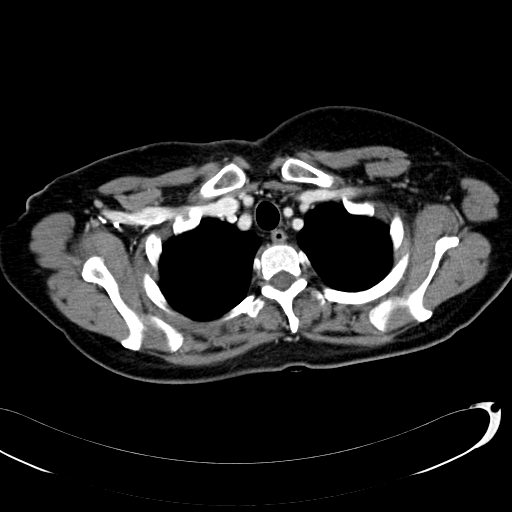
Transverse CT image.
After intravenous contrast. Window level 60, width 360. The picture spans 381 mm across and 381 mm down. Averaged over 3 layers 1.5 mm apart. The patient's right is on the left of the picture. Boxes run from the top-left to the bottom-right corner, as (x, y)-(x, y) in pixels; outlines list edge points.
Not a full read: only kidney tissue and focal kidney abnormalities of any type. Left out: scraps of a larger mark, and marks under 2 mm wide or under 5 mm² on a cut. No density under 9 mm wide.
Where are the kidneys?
This slice is about 24 cm above the level of the kidneys and shows no kidney.
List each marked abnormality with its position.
None.